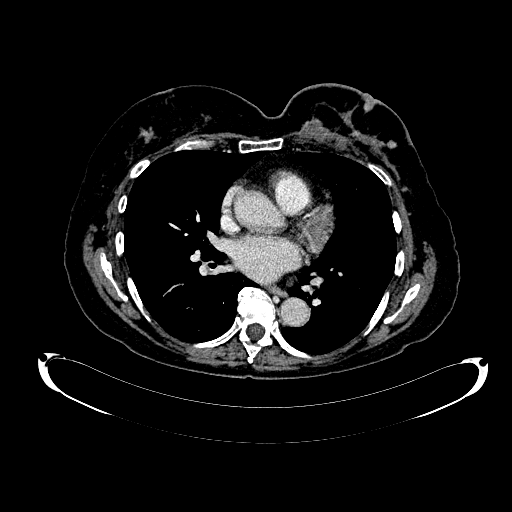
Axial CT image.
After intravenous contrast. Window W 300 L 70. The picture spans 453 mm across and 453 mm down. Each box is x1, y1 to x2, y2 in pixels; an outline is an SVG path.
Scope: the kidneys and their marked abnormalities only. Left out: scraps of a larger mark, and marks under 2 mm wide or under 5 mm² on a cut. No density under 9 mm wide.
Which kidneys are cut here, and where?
This slice is roughly 12 cm above the level of the kidneys and shows no kidney.
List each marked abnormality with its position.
None.